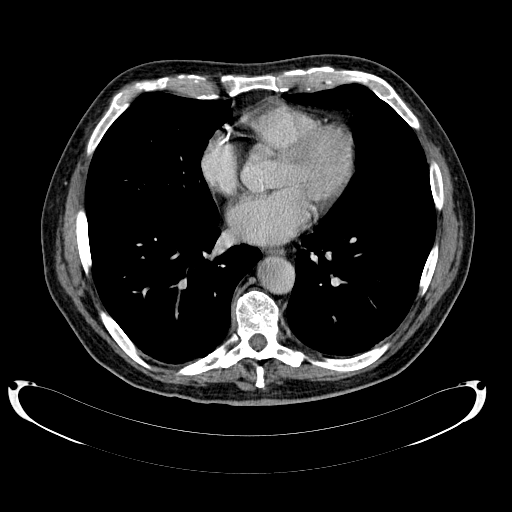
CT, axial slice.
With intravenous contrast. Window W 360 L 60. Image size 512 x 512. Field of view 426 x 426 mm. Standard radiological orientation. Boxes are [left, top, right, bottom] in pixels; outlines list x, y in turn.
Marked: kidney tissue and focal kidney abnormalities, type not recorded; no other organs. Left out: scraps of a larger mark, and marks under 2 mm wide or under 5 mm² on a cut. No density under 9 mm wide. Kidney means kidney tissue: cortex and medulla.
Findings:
This slice is roughly 9 cm above the level of the kidneys and shows no kidney.